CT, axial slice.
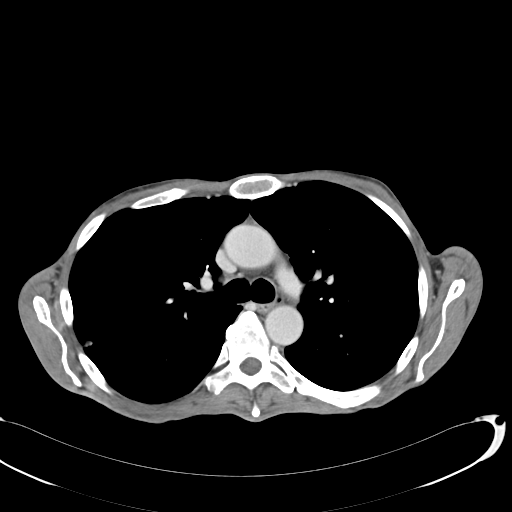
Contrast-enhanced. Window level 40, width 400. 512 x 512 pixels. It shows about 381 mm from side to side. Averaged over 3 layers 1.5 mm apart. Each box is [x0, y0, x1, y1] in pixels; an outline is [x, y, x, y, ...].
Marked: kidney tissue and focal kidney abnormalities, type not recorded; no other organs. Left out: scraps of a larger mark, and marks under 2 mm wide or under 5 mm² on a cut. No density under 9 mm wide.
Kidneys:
No kidney is on this slice, which lies roughly 23 cm above the level of the kidney.